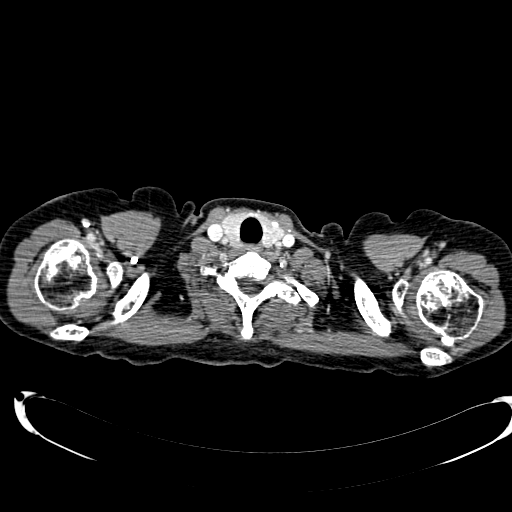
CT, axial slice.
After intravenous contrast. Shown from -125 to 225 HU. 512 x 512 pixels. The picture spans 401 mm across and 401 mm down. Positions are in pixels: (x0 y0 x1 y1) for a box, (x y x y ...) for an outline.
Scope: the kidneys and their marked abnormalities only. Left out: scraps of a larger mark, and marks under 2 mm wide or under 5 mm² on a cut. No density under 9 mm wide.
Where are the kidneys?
The slice lies above the level of the kidneys, by about 29 cm; no kidney tissue is cut.
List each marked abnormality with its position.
None.